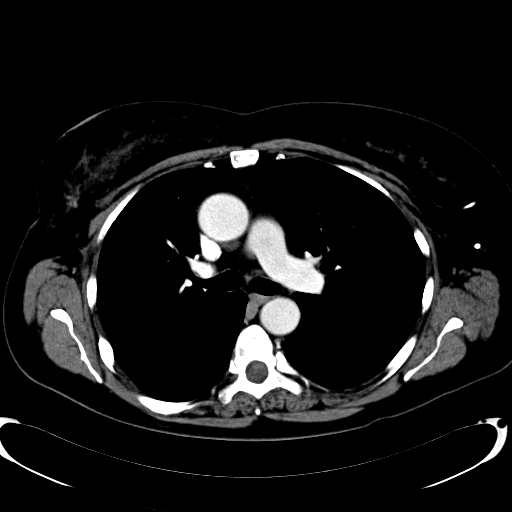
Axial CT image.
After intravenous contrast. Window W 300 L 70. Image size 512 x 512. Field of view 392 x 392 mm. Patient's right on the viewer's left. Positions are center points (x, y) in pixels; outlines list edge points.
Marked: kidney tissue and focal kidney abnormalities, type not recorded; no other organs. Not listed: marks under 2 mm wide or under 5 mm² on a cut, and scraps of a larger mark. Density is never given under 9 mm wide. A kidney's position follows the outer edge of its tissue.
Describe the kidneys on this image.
This slice is roughly 18 cm above the level of the kidneys and shows no kidney.